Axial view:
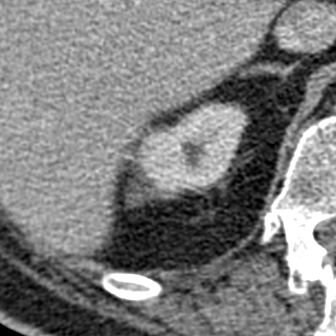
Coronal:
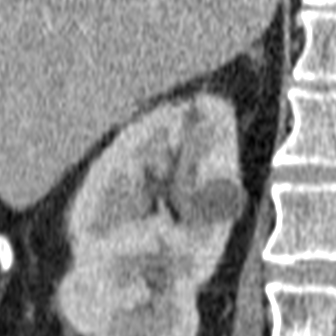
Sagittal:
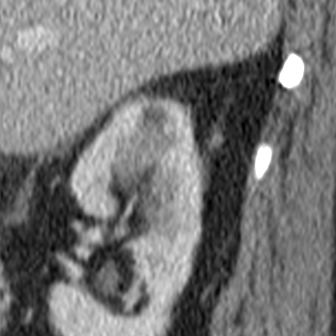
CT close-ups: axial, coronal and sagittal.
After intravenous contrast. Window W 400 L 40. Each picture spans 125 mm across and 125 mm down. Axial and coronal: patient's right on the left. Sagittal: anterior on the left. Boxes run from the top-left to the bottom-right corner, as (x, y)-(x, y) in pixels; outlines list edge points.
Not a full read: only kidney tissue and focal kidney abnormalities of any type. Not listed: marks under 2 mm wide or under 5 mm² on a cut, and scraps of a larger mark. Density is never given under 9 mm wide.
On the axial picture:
Right kidney tissue: outline (210, 106) (228, 106) (242, 113) (244, 118) (244, 128) (240, 136) (238, 148) (233, 157) (233, 161) (224, 174) (213, 183) (201, 186) (195, 190) (188, 190) (180, 194) (174, 194) (172, 196) (155, 199) (156, 189) (154, 185) (142, 177) (134, 178) (136, 163) (143, 149) (153, 137) (165, 131) (173, 130) (194, 113); the slice crosses its upper third.
The right kidney has a focal abnormality of 1.3 x 1.1 cm, posterolateral part, at (121, 175)-(158, 212); mean about 10 HU, near water density. The right kidney has a focal abnormality of 1.0 x 0.8 cm, outline (187, 141) (194, 144) (202, 144) (205, 150) (206, 154) (202, 155) (200, 157) (200, 161) (198, 163) (198, 165) (196, 166) (189, 165) (189, 163) (187, 161) (187, 154) (181, 150) (181, 146) (183, 142).
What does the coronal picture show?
Right kidney tissue: outline (208, 87) (218, 92) (220, 96) (234, 108) (237, 127) (238, 177) (242, 180) (243, 187) (239, 187) (229, 179) (209, 179) (199, 185) (198, 181) (191, 174) (186, 164) (182, 160) (177, 159) (161, 176) (149, 177) (142, 189) (147, 204) (156, 211) (166, 212) (176, 224) (179, 224) (187, 212) (193, 212) (197, 216) (197, 221) (206, 227) (223, 224) (230, 220) (235, 221) (219, 262) (209, 280) (197, 291) (195, 298) (195, 304) (198, 313) (197, 335) (81, 335) (69, 323) (58, 299) (59, 288) (67, 271) (72, 265) (73, 245) (68, 234) (68, 221) (75, 205) (75, 200) (79, 189) (85, 183) (92, 165) (99, 161) (102, 155) (116, 141) (120, 132) (126, 127) (148, 111) (155, 107) (161, 106) (168, 100) (191, 99) (198, 91) (partly outside the picture).
The right kidney has a focal abnormality of 1.0 x 0.7 cm, upper third, outline (192, 103) (200, 108) (203, 118) (196, 125) (194, 129) (191, 131) (187, 130) (183, 125) (185, 121) (186, 113) (190, 108) (190, 105). 2.3 x 1.8 cm focal abnormality of the right kidney, medial part, at (184, 177)-(249, 230).
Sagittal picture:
Right kidney tissue: outline (143, 96) (150, 96) (154, 99) (168, 99) (175, 106) (190, 112) (190, 137) (197, 156) (201, 177) (205, 181) (201, 199) (203, 222) (198, 226) (199, 234) (193, 254) (190, 274) (184, 282) (184, 286) (180, 294) (173, 301) (167, 326) (160, 335) (61, 335) (51, 318) (51, 294) (60, 283) (78, 284) (85, 288) (89, 294) (95, 297) (97, 301) (102, 304) (113, 316) (136, 316) (151, 301) (144, 284) (137, 278) (133, 258) (133, 245) (143, 234) (148, 217) (166, 205) (157, 193) (157, 182) (155, 177) (151, 172) (142, 170) (128, 179) (115, 180) (111, 189) (112, 202) (110, 205) (116, 210) (103, 212) (100, 214) (92, 213) (76, 201) (72, 192) (71, 182) (76, 166) (80, 162) (86, 150) (93, 145) (99, 133) (123, 107) (127, 106) (135, 99) (partly outside the picture).
Focal abnormality of the right kidney, at (134, 190)-(169, 215); only its edge is cut here. Focal abnormality of the right kidney, upper third, 1.0 x 1.0 cm, at (140, 101)-(169, 132).
The focal abnormality at (179, 139)-(208, 168) (axial), (181, 101)-(205, 133) (coronal) and (140, 101)-(169, 132) (sagittal) is one and the same: right kidney, upper third, 9 x 9 x 10 mm (transverse x AP x craniocaudal).